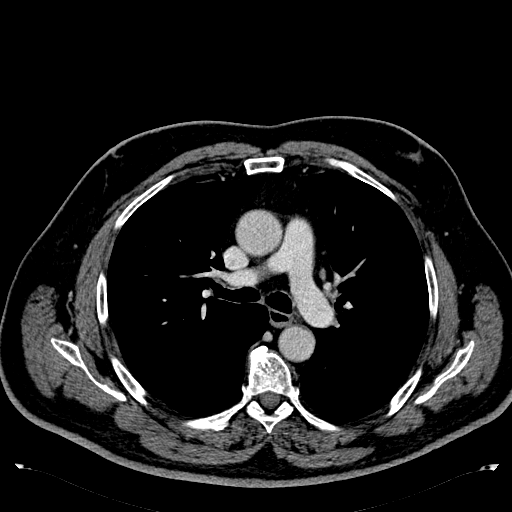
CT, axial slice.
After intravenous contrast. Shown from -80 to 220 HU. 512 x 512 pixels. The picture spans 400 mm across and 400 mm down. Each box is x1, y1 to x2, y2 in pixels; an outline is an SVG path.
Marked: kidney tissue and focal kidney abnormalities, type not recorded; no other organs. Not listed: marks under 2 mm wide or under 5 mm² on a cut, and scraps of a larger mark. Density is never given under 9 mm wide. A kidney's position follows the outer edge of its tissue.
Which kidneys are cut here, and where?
This slice is about 16 cm above the level of the kidneys and shows no kidney.
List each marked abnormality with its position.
None.